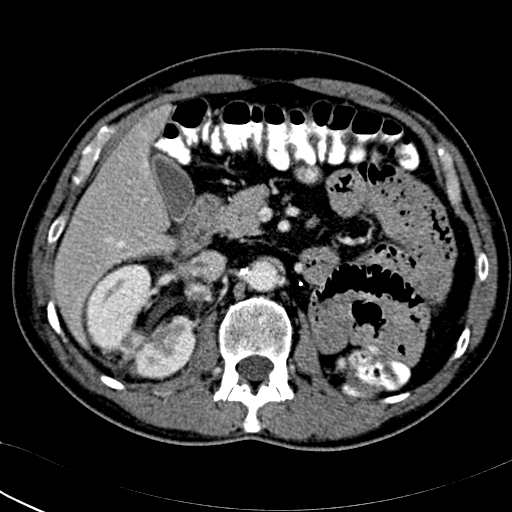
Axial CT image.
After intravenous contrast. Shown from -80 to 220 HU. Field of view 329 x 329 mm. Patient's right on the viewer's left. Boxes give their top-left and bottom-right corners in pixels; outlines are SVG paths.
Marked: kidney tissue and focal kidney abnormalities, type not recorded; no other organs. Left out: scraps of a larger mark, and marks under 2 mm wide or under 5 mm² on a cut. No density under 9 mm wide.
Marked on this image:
Right kidney tissue: outline M123 268H143L147 269L149 273V294L147 298L137 307L131 322L133 326L136 327L144 337L171 339L173 336L178 334L182 330L177 326V323L173 318L185 317L190 321L191 319L193 320V329L191 331V335V336L193 334V342L195 335V349L193 346V348H191L187 360L174 373L168 375H161L157 377H148L141 374H135L123 353L119 351H121V350H117L119 349L112 346H99L94 341L89 331V304L94 289L101 281L106 279L113 272Z; the slice crosses its mid portion. The left kidney is absent.
- Right renal focal abnormality, outline M173 320L177 322V325L182 330L180 331L179 334L174 336L172 339H157L156 336L154 335L155 330L160 326L170 324Z; only its edge is cut here.